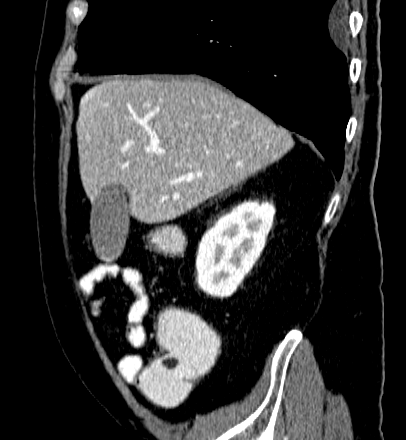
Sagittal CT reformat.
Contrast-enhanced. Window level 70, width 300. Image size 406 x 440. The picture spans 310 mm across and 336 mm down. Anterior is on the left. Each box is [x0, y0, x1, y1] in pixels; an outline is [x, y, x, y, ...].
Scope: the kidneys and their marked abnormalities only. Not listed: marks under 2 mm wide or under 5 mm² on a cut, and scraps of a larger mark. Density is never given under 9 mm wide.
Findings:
Right kidney tissue: outline [243, 202, 258, 202, 260, 206, 261, 206, 264, 202, 271, 204, 275, 211, 273, 216, 272, 228, 267, 235, 267, 242, 262, 253, 255, 262, 255, 265, 252, 267, 250, 273, 243, 279, 241, 284, 233, 293, 231, 293, 227, 297, 213, 297, 206, 293, 200, 287, 199, 282, 197, 280, 196, 261, 197, 254, 199, 252, 200, 242, 203, 240, 208, 230, 216, 223, 219, 218, 226, 214, 229, 214, 236, 206, 240, 206].
Right renal focal lesion, at [258, 201, 264, 207]; smaller than 5 mm in this plane.